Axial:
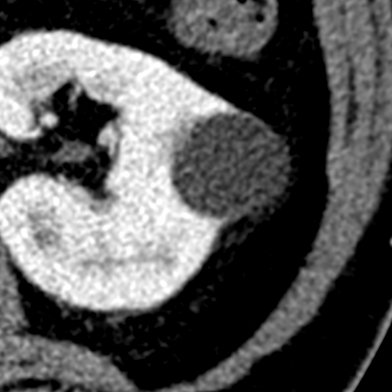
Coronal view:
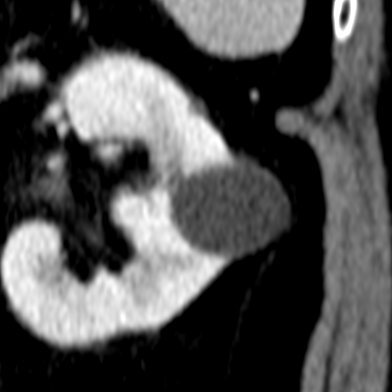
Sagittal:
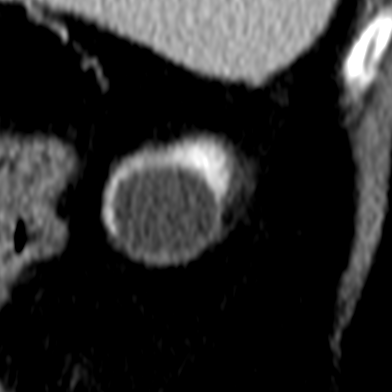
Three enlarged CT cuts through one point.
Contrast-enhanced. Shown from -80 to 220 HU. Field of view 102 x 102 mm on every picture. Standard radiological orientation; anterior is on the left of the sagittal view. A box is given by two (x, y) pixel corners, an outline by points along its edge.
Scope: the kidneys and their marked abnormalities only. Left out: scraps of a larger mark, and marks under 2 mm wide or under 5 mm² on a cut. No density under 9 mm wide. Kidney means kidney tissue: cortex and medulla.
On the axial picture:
Left kidney tissue: outline (36, 31) (74, 31) (90, 36) (103, 44) (127, 47) (158, 57) (185, 73) (201, 89) (225, 107) (224, 112) (196, 120) (190, 128) (185, 128) (180, 133) (172, 148) (172, 167) (170, 169) (173, 185) (181, 201) (189, 209) (201, 215) (217, 218) (225, 227) (215, 237) (204, 259) (194, 269) (188, 280) (172, 296) (156, 307) (145, 307) (142, 310) (87, 310) (84, 307) (60, 302) (41, 291) (20, 270) (1, 239) (1, 198) (26, 170) (45, 170) (59, 181) (74, 186) (87, 199) (103, 199) (106, 206) (109, 198) (109, 185) (112, 176) (122, 156) (122, 122) (120, 117) (81, 89) (58, 89) (47, 97) (38, 112) (37, 133) (29, 136) (2, 133) (0, 129) (0, 52) (15, 39), cut through its middle third.
Left renal focal lesion, at (31, 230)-(48, 245); only its edge is cut here.
Focal lesion of the left kidney, lateral part, 32 mm, outline (234, 107) (264, 123) (277, 136) (280, 144) (288, 153) (291, 169) (280, 193) (267, 204) (256, 207) (232, 223) (221, 223) (216, 218) (200, 215) (188, 209) (181, 202) (173, 186) (170, 172) (172, 147) (180, 132) (184, 128) (189, 128) (195, 120) (206, 118) (217, 112) (229, 112); attenuation near 5 HU, near water density.
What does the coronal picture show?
Left kidney tissue: outline (113, 51) (138, 54) (152, 60) (175, 76) (201, 112) (219, 129) (229, 146) (237, 152) (227, 162) (217, 162) (185, 179) (173, 180) (170, 184) (172, 216) (183, 237) (202, 252) (219, 254) (228, 263) (189, 305) (159, 328) (125, 329) (118, 334) (87, 342) (55, 341) (35, 333) (14, 304) (2, 277) (4, 245) (20, 222) (29, 216) (40, 215) (60, 227) (71, 277) (74, 281) (112, 283) (120, 282) (126, 276) (125, 266) (132, 250) (114, 204) (122, 192) (129, 189) (139, 189) (143, 186) (147, 171) (146, 159) (137, 149) (109, 145) (100, 139) (91, 138) (69, 119) (63, 98) (66, 81) (87, 59) (101, 52).
- 32 mm focal lesion of the left kidney, lateral part, outline (240, 152) (245, 152) (262, 167) (271, 169) (278, 176) (284, 193) (290, 198) (291, 207) (285, 217) (283, 228) (273, 235) (266, 247) (242, 259) (229, 260) (218, 254) (203, 253) (183, 238) (172, 217) (170, 183) (175, 179) (184, 179) (216, 162) (226, 162).
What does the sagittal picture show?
Left kidney tissue: outline (176, 141) (215, 145) (229, 157) (231, 173) (227, 194) (224, 198) (218, 196) (205, 180) (190, 169) (179, 163) (160, 159) (148, 159) (138, 167) (131, 169) (121, 179) (114, 180) (114, 171) (122, 161) (138, 152) (158, 148).
- 30 mm focal lesion of the left kidney, outline (148, 158) (180, 162) (201, 175) (217, 193) (222, 203) (220, 231) (214, 241) (208, 243) (198, 252) (173, 260) (139, 260) (133, 258) (127, 247) (117, 239) (110, 209) (113, 188) (129, 169).
The focal lesion at (168, 105)-(293, 225) (axial), (168, 150)-(293, 262) (coronal) and (108, 156)-(224, 262) (sagittal) is one and the same: left kidney, lateral part, at the junction of the lower third and middle third, 32 x 30 x 28 mm (transverse x AP x craniocaudal).